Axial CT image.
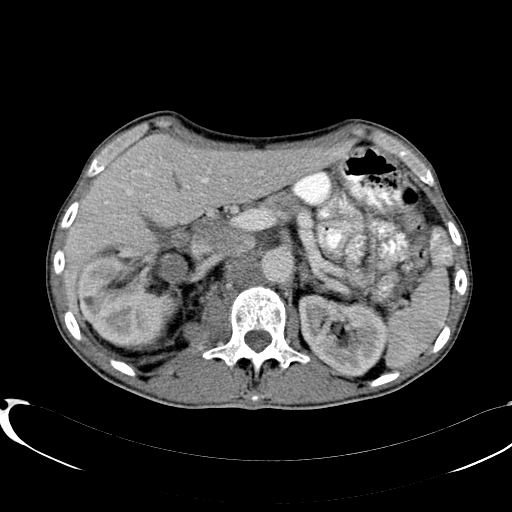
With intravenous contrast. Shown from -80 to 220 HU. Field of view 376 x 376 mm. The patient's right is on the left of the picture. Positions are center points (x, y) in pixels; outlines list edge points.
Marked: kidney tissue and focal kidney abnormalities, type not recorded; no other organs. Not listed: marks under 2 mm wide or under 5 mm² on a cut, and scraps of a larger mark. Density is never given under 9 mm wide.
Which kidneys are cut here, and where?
Right kidney tissue: outline (102, 255) (109, 255) (112, 257) (122, 259) (123, 261) (133, 262) (135, 266) (139, 269) (139, 277) (140, 277) (141, 272) (142, 274) (143, 272) (145, 274) (143, 290) (146, 294) (155, 297) (169, 296) (175, 300) (175, 306) (169, 313) (165, 321) (162, 334) (157, 342) (149, 344) (142, 348) (124, 346) (112, 342) (102, 337) (95, 329) (92, 323) (84, 316) (78, 298) (79, 281) (81, 279) (82, 272) (86, 266). Left kidney tissue: outline (318, 295) (328, 301) (335, 302) (337, 304) (345, 304) (348, 306) (360, 304) (381, 315) (385, 325) (385, 344) (383, 352) (378, 361) (362, 375) (347, 376) (346, 374) (339, 373) (334, 368) (325, 364) (312, 352) (302, 336) (302, 326) (300, 324) (299, 310) (300, 301) (305, 296).
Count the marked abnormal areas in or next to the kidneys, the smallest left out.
One.
The right kidney has a lesion of 8 mm, lateral part, at center (88, 300).
No lesion is recorded in the left kidney on this cut.